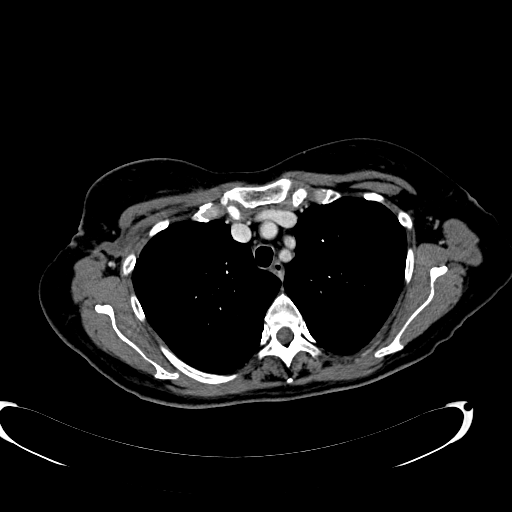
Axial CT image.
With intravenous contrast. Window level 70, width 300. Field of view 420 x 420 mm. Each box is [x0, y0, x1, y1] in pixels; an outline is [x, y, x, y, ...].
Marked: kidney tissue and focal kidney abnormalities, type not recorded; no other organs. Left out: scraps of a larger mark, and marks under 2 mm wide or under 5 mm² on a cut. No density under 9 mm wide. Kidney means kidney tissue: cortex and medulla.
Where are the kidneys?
The slice lies above the level of the kidneys, by about 20 cm; no kidney tissue is cut.
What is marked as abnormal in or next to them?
None.